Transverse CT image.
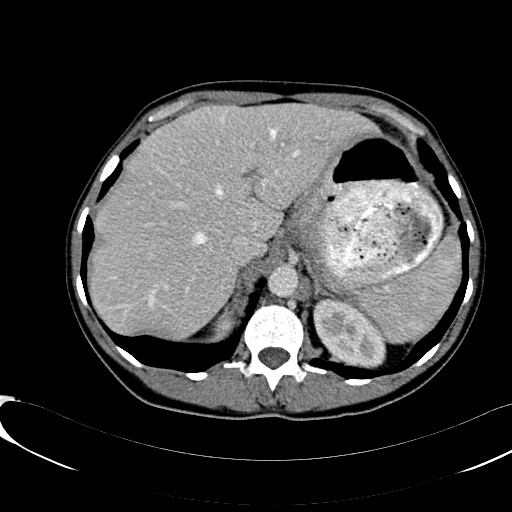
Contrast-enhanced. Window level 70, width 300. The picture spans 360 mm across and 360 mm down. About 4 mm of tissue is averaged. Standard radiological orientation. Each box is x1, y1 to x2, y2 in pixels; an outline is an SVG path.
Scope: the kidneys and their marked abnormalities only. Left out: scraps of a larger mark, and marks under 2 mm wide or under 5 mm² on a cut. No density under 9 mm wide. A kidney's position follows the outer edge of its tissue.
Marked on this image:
Right kidney tissue: outline M226 314L227 316L232 317L233 326L229 333L225 337L220 338L218 337L214 330L219 318L224 316Z, at the level of its upper pole. Left kidney tissue: outline M328 299L333 301L344 302L353 306L375 327L381 336L385 347V355L381 364L376 366H363L348 363L342 361L328 350L319 337L314 327L313 319L315 306L321 301Z; the slice crosses its upper pole.
No abnormality is recorded in either kidney on this cut.